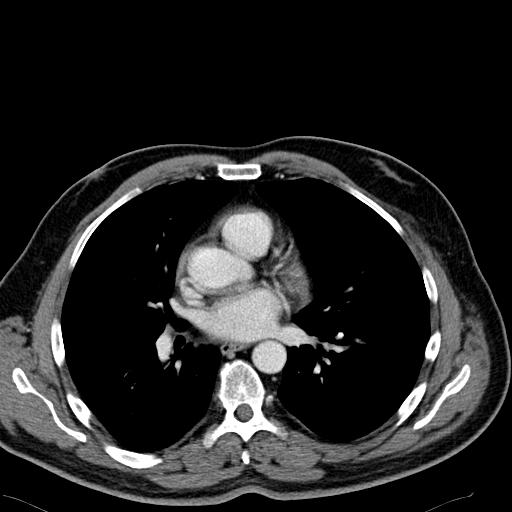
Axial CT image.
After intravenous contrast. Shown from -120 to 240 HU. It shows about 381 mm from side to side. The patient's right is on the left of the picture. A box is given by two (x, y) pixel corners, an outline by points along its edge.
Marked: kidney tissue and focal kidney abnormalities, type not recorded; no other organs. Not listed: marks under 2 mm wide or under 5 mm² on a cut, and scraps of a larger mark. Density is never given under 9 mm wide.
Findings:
The slice lies above the level of the kidneys, by roughly 13 cm; no kidney tissue is cut.